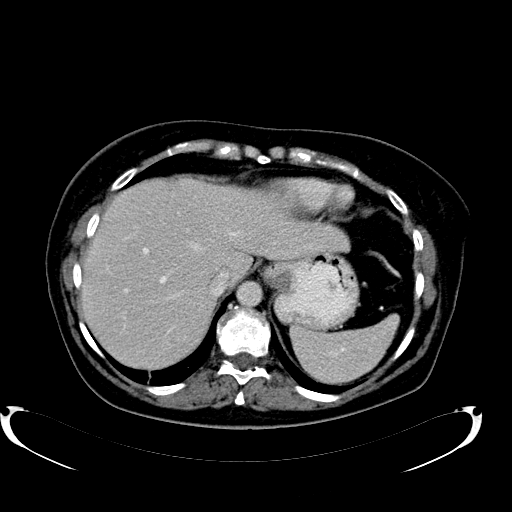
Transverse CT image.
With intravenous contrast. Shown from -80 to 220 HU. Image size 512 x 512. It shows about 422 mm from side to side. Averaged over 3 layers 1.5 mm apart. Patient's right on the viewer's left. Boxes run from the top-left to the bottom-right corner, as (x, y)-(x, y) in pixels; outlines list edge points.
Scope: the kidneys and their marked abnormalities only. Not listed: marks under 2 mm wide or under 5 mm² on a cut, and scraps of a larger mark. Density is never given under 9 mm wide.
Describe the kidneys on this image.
This slice is roughly 3 cm above the level of the kidneys and shows no kidney.